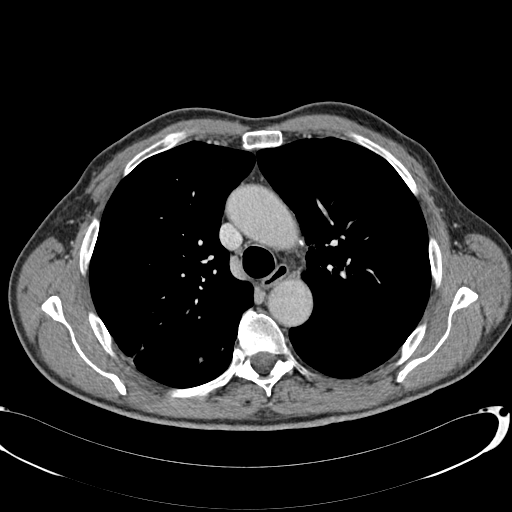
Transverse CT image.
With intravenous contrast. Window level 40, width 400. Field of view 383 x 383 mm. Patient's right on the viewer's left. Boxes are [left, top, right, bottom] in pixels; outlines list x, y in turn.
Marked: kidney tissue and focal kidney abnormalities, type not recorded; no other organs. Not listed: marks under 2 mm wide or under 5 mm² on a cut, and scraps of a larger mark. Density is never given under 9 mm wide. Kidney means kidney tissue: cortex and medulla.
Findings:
This slice is about 21 cm above the level of the kidneys and shows no kidney.